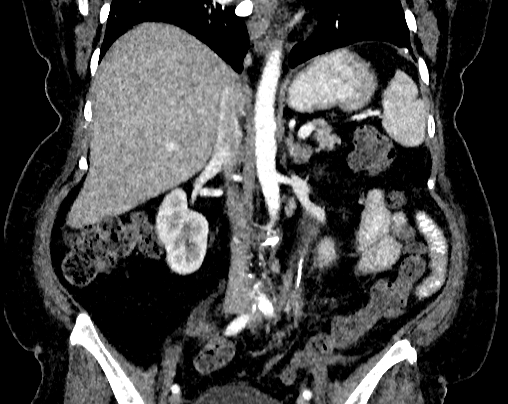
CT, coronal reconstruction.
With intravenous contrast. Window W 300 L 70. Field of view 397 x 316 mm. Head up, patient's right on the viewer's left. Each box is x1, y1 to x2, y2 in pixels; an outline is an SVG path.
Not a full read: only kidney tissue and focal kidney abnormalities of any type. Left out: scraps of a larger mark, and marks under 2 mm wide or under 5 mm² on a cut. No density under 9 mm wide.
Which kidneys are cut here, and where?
Right kidney tissue: x1=154 y1=187 x2=211 y2=278. Left kidney x1=317 y1=241 x2=336 y2=263.
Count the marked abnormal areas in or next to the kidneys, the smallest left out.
None.
No focal abnormality is marked in either kidney on this image.